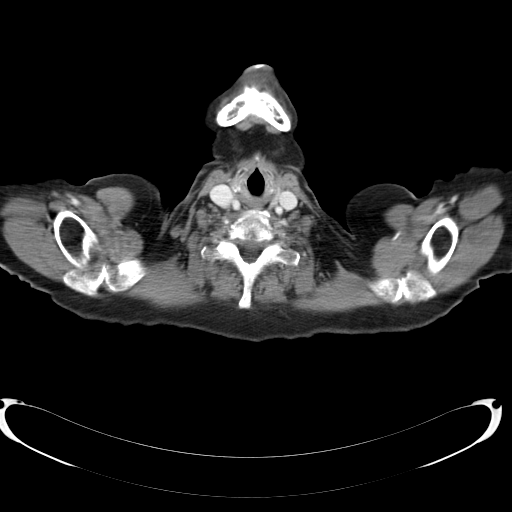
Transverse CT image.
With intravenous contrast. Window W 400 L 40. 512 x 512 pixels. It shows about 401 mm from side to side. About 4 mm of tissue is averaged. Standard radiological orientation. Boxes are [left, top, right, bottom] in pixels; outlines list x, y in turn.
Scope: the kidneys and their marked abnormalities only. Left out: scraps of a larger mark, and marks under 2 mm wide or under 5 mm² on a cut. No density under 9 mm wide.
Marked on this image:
This slice is roughly 25 cm above the level of the kidneys and shows no kidney.